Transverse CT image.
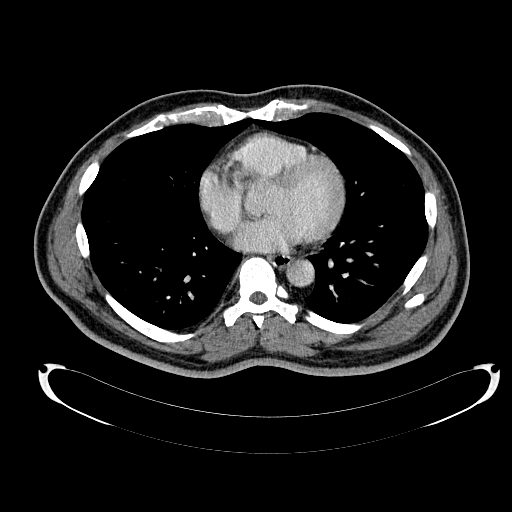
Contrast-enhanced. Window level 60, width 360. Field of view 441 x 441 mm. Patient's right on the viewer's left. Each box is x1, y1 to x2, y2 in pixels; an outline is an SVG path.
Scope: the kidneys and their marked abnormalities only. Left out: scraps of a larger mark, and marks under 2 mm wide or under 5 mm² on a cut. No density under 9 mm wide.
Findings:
No kidney is on this slice, which lies about 9 cm above the level of the kidneys.